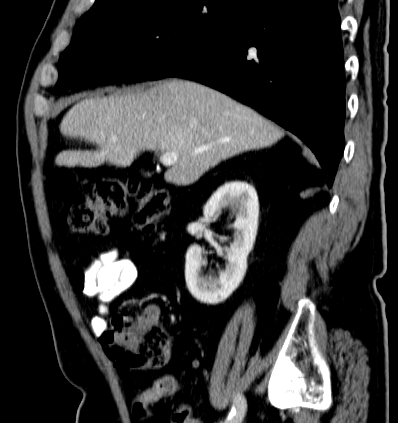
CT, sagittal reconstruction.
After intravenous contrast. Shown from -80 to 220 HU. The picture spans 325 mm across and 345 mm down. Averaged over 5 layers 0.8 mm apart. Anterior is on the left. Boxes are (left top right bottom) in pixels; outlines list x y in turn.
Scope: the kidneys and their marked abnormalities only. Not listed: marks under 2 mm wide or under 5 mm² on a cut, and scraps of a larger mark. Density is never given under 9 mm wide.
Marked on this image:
Right kidney (183 178 261 307).